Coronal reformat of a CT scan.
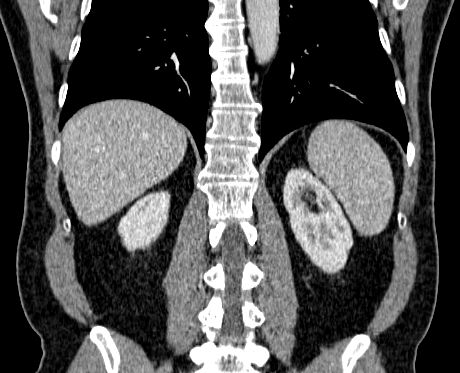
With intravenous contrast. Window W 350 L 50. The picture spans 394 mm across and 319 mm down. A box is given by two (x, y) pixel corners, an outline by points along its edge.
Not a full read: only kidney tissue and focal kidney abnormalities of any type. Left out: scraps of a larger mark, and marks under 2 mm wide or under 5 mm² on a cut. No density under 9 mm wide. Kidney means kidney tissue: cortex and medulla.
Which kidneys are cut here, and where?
The right renal parenchyma is at (116, 190)-(172, 251). Left kidney tissue: (282, 166)-(354, 274).
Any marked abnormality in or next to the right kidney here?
No. No focal abnormality is marked in the right kidney on this image.
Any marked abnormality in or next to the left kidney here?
No. No focal abnormality is marked in the left kidney on this image.